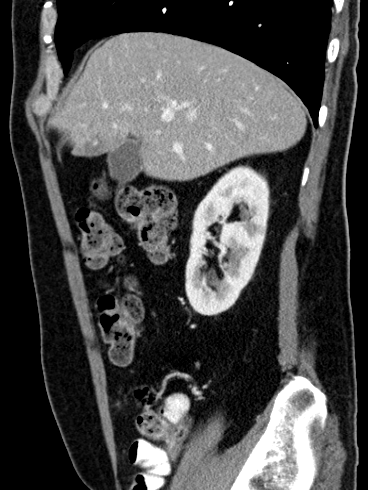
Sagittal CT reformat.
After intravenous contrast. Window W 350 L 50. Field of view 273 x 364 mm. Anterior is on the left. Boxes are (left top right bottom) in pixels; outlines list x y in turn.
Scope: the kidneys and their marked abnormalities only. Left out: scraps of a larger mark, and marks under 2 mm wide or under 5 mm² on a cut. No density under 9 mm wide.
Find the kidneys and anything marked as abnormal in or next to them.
Right kidney (183 165 270 318).
No focal lesion is recorded in the right kidney on this cut.